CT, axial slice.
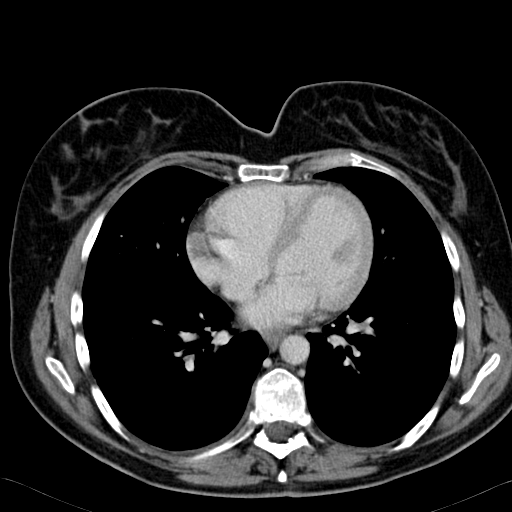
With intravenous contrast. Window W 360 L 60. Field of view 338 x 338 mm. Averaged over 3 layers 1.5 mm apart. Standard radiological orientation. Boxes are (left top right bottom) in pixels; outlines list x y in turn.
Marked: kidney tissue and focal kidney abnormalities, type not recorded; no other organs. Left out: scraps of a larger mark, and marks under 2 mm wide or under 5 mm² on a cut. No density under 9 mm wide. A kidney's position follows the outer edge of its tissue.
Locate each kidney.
The slice lies above the level of the kidneys, by roughly 8 cm; no kidney tissue is cut.
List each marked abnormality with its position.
None.